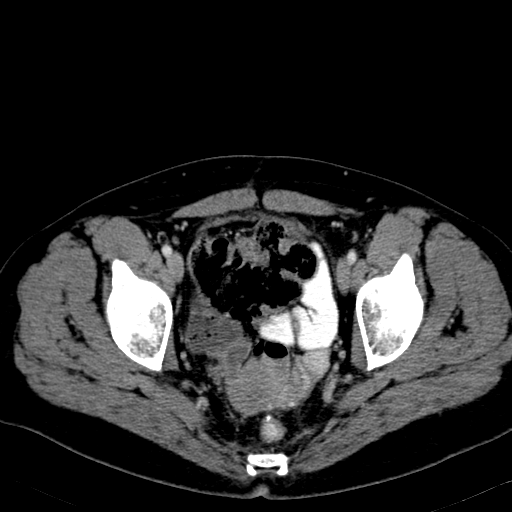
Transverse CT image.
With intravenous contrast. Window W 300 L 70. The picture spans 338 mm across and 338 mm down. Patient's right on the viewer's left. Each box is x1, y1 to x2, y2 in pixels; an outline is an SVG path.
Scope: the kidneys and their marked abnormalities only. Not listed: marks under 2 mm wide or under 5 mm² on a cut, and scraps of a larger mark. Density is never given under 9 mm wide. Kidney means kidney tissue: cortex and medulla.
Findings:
No kidney is on this slice, which lies roughly 13 cm below the level of the kidneys.